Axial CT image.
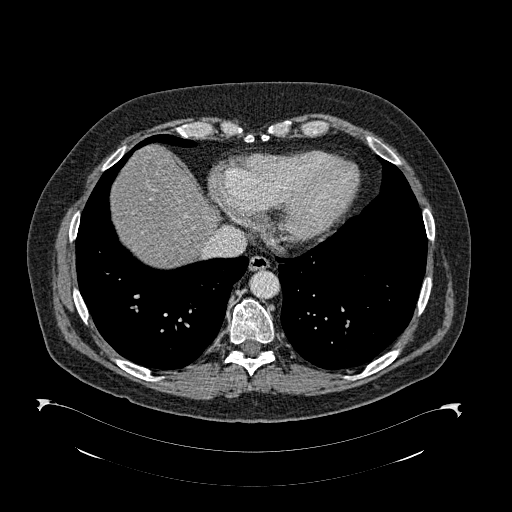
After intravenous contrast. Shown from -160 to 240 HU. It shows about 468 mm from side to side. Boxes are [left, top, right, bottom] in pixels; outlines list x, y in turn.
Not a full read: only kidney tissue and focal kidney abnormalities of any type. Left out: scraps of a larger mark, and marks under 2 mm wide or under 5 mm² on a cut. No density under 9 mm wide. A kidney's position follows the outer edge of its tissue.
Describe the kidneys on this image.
This slice is roughly 7 cm above the level of the kidneys and shows no kidney.